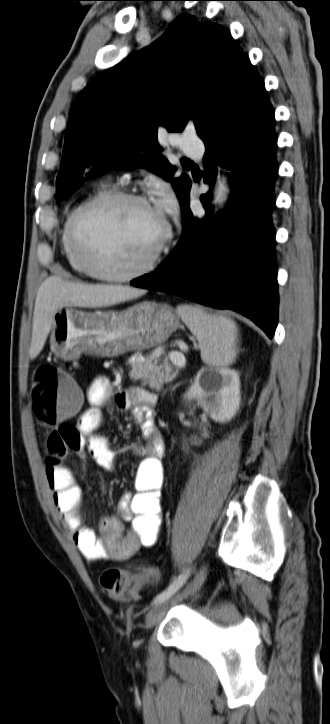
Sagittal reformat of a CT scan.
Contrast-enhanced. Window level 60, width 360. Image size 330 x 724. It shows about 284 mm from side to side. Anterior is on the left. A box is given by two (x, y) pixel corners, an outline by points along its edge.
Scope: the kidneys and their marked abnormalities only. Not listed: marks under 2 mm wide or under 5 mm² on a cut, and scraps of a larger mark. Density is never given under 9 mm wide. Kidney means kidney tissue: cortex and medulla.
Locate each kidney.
Left kidney tissue: outline (220, 367) (238, 370) (241, 383) (241, 402) (233, 419) (225, 421) (215, 421) (210, 418) (207, 412) (197, 402) (186, 399) (185, 394) (188, 392) (190, 388) (190, 378) (201, 368) (201, 387) (205, 390) (210, 391) (220, 390) (223, 386) (222, 378) (217, 371) (217, 368).
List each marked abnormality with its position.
- 22 mm lesion of the left kidney, lower pole, at (180, 433)-(204, 459); on this cut it lies apart from the kidney tissue, which it reaches on other slices; about 5 HU inside.
- Left renal lesion, at (180, 399)-(200, 409); only its edge is cut here.
- The left kidney has a lesion of 26 mm, upper pole, at (199, 364)-(225, 393); about 5 HU inside, hypodense to the adjacent parenchyma (85 HU).